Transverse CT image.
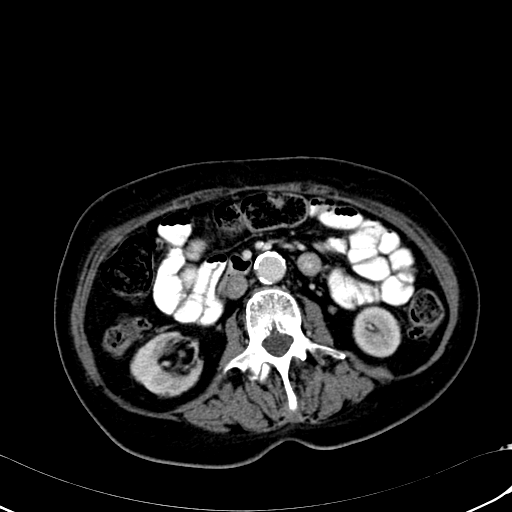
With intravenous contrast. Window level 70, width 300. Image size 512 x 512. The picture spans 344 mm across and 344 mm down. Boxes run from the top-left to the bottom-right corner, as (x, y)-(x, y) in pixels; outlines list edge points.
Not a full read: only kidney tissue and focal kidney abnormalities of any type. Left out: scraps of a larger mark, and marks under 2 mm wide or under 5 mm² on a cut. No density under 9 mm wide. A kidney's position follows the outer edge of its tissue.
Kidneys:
Right kidney tissue: outline (171, 332) (181, 334) (179, 337) (172, 338) (168, 342) (164, 353) (158, 361) (161, 367) (166, 372) (171, 375) (179, 377) (189, 372) (194, 362) (201, 360) (201, 374) (194, 386) (185, 392) (172, 397) (169, 397) (167, 392) (165, 395) (162, 395) (161, 393) (153, 393) (139, 383) (132, 373) (132, 361) (140, 349) (157, 336) (163, 333). Left kidney tissue: outline (369, 307) (383, 308) (384, 310) (388, 311) (399, 324) (400, 344) (397, 350) (390, 356) (378, 357) (366, 353) (359, 347) (359, 345) (356, 342) (356, 339) (354, 338) (354, 321) (356, 320) (356, 317) (359, 315) (360, 311), at the level of its lower pole.
Right renal focal lesion, at (164, 391)-(170, 397); seen only at its margin on this cut.